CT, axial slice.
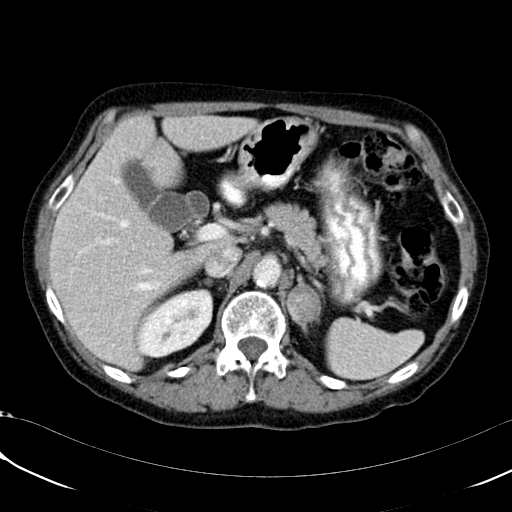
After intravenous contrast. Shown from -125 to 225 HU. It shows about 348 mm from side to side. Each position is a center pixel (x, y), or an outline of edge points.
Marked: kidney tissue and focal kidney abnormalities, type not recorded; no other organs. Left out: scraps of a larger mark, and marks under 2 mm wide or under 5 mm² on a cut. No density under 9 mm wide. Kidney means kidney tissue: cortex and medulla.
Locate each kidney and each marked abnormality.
Right kidney tissue: outline (194, 290) (205, 290) (210, 295) (212, 300) (213, 312) (211, 324) (202, 335) (192, 345) (182, 348) (182, 350) (177, 350) (174, 353) (164, 357) (150, 357) (149, 355) (142, 353) (139, 349) (139, 333) (148, 314) (162, 302) (178, 294), cut through its upper third. The left kidney is not seen on this cut.
No abnormality is recorded in the right kidney on this cut.